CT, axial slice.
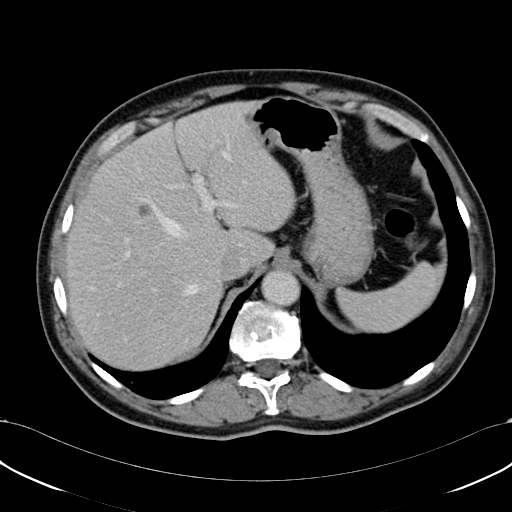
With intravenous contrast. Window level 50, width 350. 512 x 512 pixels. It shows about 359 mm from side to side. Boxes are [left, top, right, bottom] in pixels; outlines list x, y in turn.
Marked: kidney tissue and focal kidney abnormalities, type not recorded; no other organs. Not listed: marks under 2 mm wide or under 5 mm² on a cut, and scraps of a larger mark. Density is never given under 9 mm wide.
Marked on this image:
The slice lies above the level of the kidneys, by about 3 cm; no kidney tissue is cut.